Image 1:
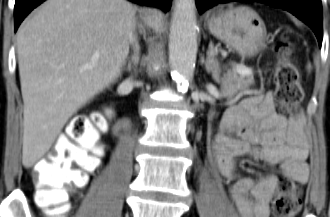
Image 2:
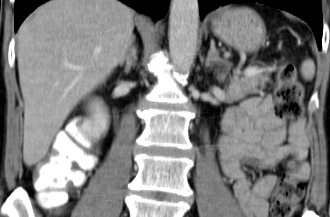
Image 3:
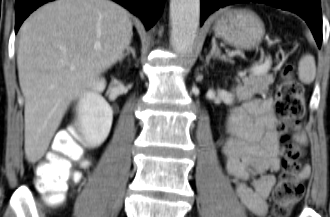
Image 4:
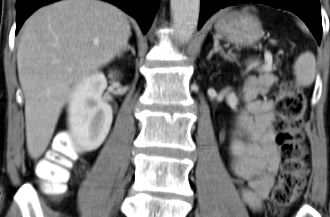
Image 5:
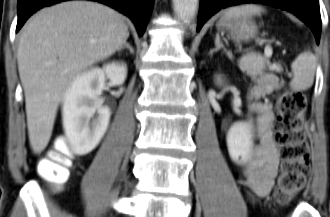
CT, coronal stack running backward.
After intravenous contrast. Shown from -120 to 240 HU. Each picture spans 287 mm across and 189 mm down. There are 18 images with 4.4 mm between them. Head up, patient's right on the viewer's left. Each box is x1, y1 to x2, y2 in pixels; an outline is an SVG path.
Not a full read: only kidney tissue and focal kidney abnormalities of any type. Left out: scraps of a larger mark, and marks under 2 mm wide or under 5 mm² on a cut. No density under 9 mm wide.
The right kidney comes into view on image 2. The left kidney comes into view on image 5. Image 5: right kidney x1=59 y1=59 x2=129 y2=158. Left renal lesion, seen on image 5, x1=237 y1=155 x2=242 y2=161; smaller than 5 mm in this plane.
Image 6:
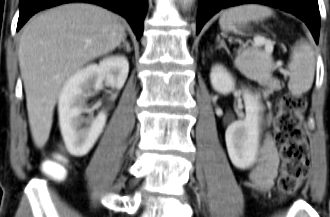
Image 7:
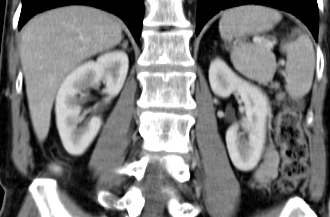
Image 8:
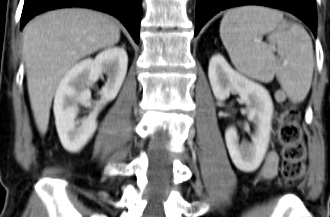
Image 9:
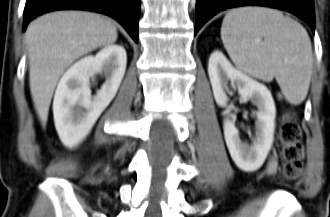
Image 7: right kidney x1=53 y1=48 x2=131 y2=159 and left kidney x1=206 y1=56 x2=272 y2=174.
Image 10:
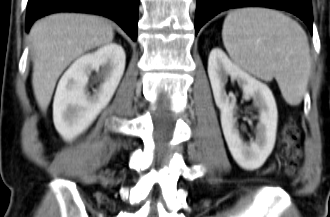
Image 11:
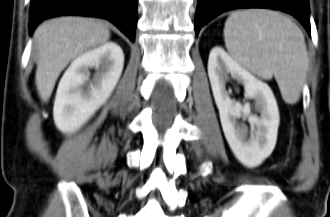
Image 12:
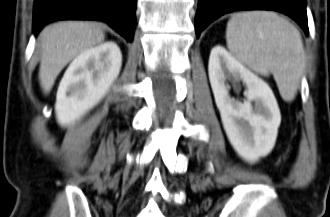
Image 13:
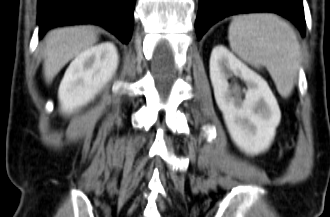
Image 10: right kidney x1=51 y1=41 x2=127 y2=143 and left kidney x1=206 y1=45 x2=280 y2=173. Lesion of the right kidney, seen on image 12, x1=66 y1=91 x2=71 y2=97; under 5 mm on this cut.
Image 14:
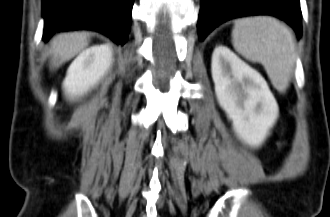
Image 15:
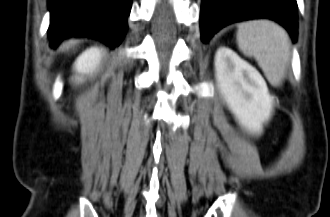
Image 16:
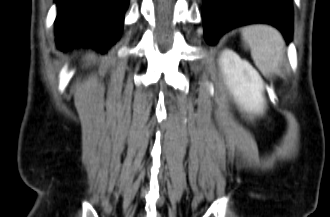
Image 16: left kidney x1=216 y1=46 x2=268 y2=118. No lesion is marked on images 14 to 16. Right kidney: last seen on image 15.
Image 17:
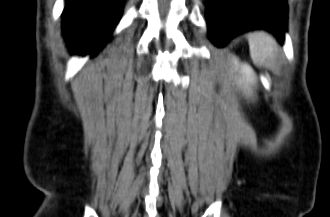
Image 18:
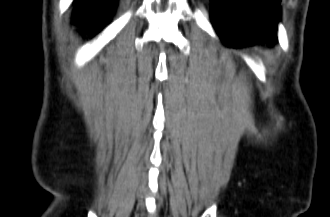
On image 17, left kidney x1=223 y1=55 x2=260 y2=100. No lesion is marked on images 17 to 18. Left kidney: last seen on image 17.
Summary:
Right kidney: about 11 cm long, about 140 mL of kidney tissue, one marked lesion.
The left kidney measures about 12 cm from pole to pole (tissue volume about 140 mL), with one marked lesion.